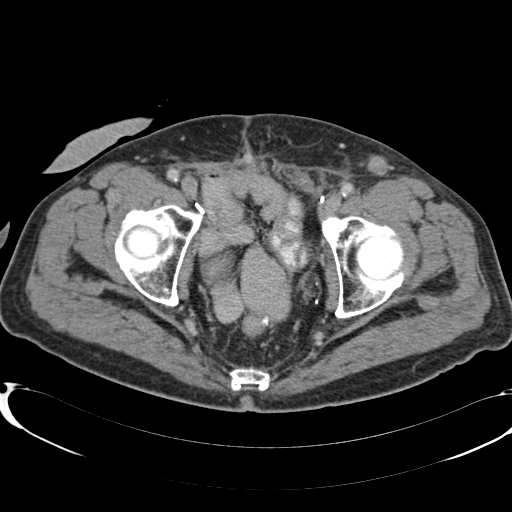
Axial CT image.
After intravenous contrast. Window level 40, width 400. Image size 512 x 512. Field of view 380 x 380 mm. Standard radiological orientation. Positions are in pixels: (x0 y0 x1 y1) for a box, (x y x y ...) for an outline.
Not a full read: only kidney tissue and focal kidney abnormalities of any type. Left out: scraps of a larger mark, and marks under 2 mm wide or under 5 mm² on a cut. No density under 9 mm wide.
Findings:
The slice lies below the level of the kidney, by about 13 cm; no kidney tissue is cut.